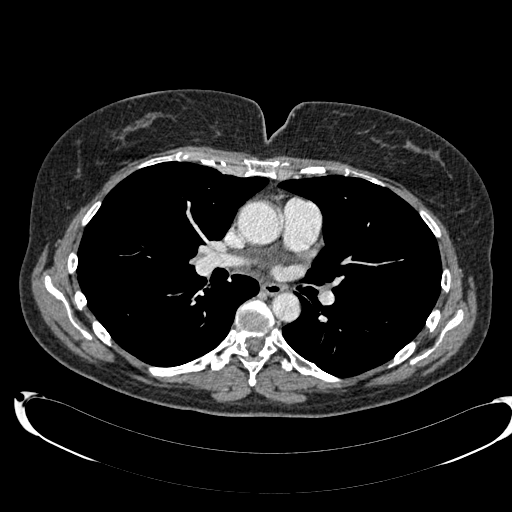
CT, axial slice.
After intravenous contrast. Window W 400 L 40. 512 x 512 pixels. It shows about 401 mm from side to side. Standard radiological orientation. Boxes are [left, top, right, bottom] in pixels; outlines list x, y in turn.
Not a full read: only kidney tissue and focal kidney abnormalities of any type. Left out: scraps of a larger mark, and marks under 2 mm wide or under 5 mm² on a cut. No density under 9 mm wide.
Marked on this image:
This slice is about 15 cm above the level of the kidneys and shows no kidney.